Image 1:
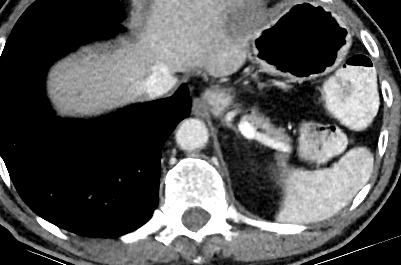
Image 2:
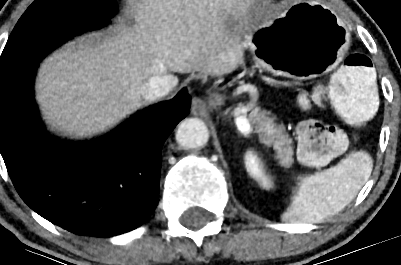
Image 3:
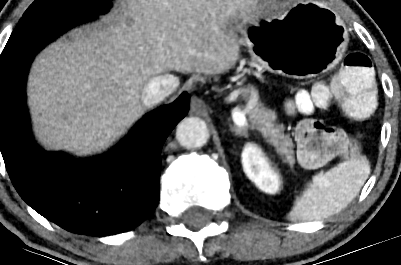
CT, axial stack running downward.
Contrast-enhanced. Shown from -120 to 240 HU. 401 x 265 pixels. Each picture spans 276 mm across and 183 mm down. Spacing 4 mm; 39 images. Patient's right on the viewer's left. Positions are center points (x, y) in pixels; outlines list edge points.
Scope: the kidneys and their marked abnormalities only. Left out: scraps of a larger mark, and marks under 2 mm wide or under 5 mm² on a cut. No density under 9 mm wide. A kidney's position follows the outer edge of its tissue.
The left kidney comes into view on image 2.
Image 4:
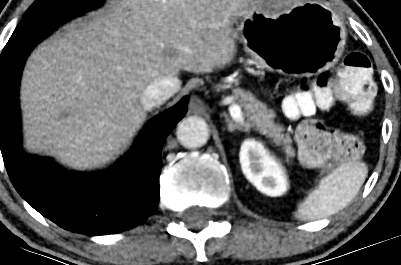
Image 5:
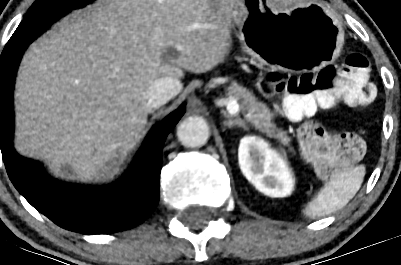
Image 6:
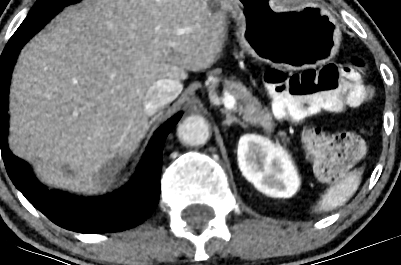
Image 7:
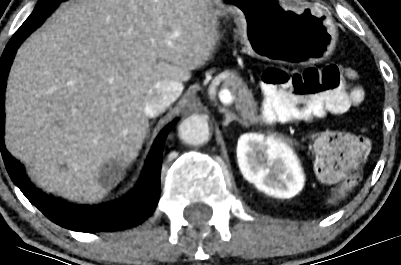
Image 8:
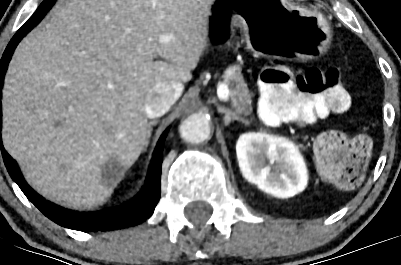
Image 5: left kidney center (267, 166). 5 x 3 mm abnormality of the left kidney, anterior upper pole, on image 4 at center (258, 139).
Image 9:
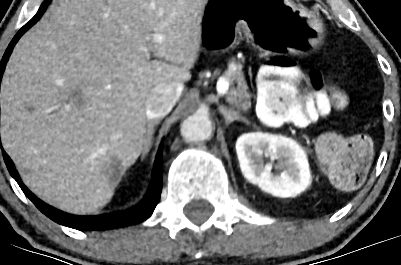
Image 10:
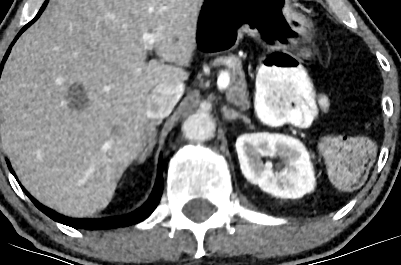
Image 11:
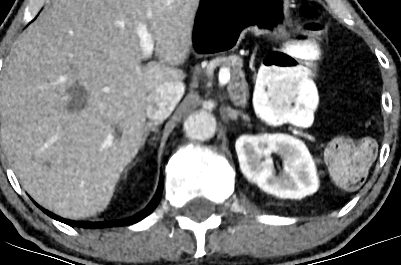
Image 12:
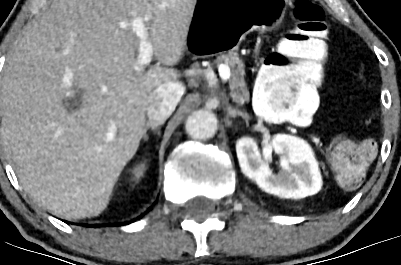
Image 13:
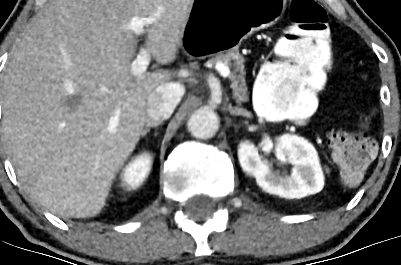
The right kidney comes into view on image 12. Image 12: right kidney center (137, 172) and left kidney center (278, 166). No abnormality is marked on images 9 to 13.
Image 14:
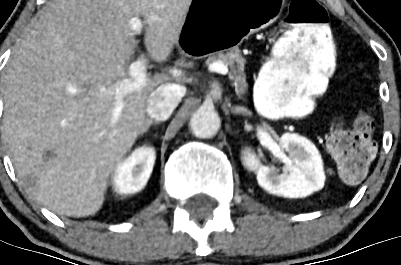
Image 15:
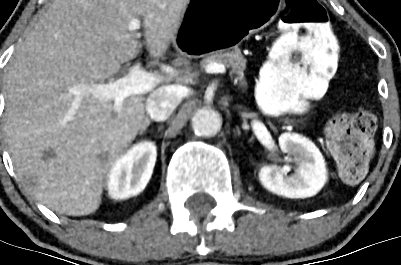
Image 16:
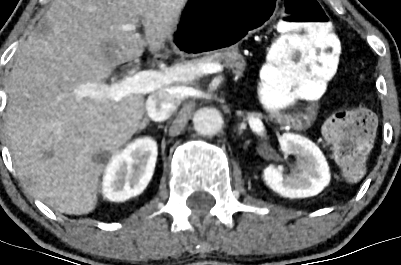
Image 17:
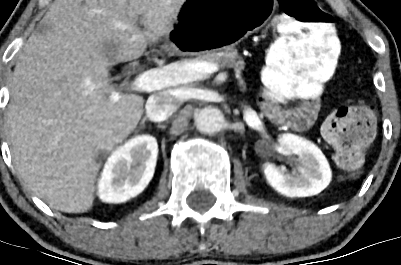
On image 17, right kidney center (128, 169) and left kidney center (297, 165). Images 14 to 17: no abnormality recorded.
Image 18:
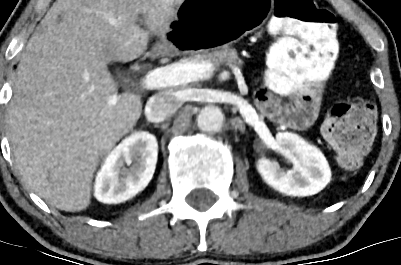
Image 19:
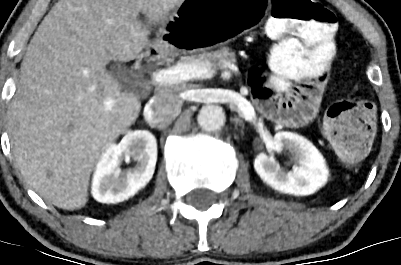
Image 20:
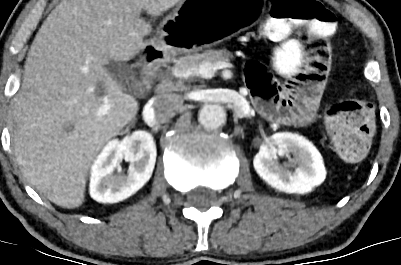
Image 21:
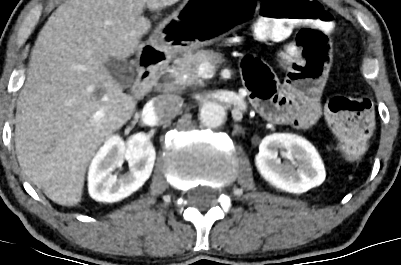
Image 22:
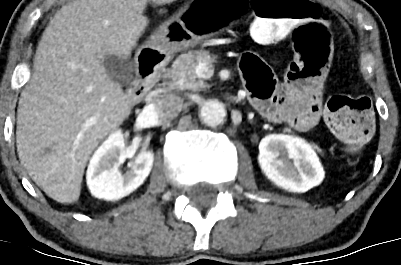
On image 22, right kidney center (120, 165) and left kidney center (291, 163).
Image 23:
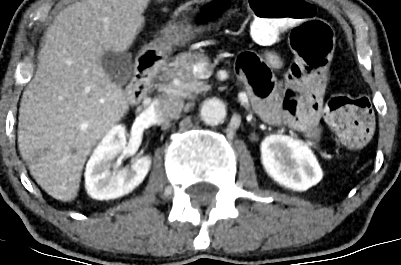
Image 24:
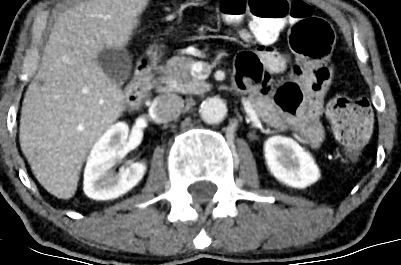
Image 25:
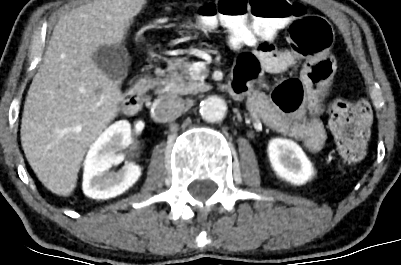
On image 23, right kidney center (117, 162) and left kidney center (291, 163). Images 23 to 25: no abnormality recorded.
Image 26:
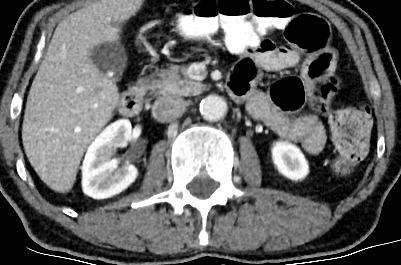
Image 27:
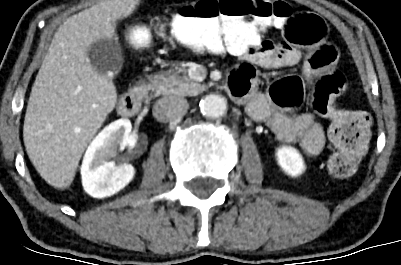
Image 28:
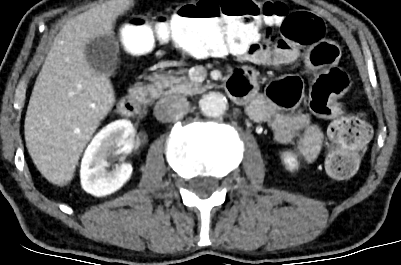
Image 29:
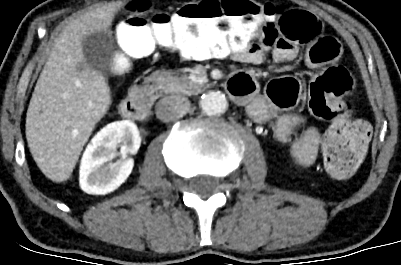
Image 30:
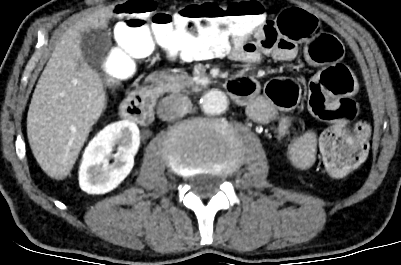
Image 29: right kidney center (110, 157). The left kidney ends on image 28.
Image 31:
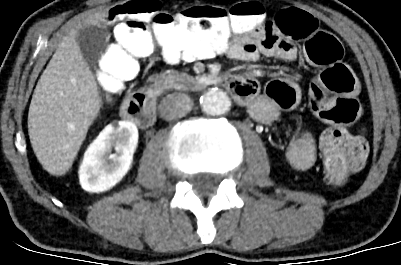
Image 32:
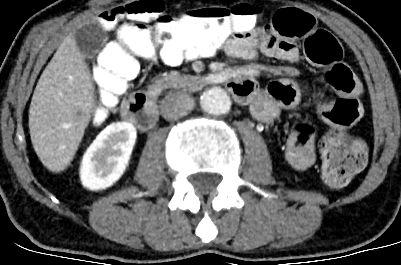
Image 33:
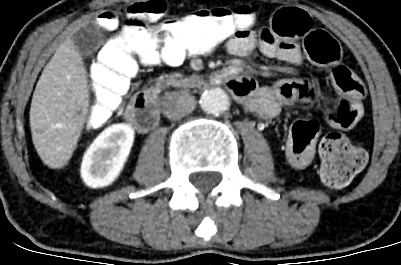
On image 31, right kidney center (108, 155). 7 x 6 mm abnormality of the right kidney, anterior lower pole, on image 31 at center (115, 124).
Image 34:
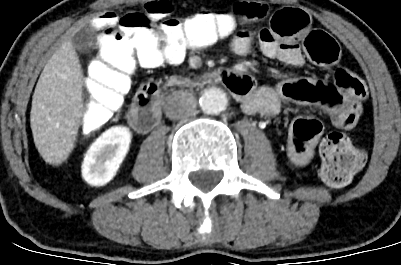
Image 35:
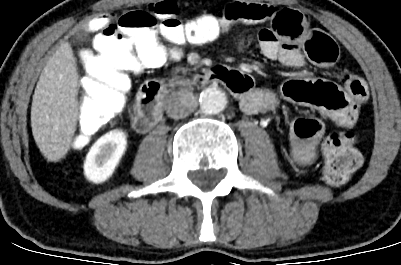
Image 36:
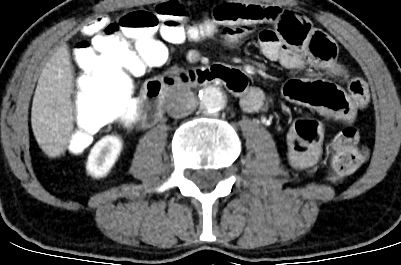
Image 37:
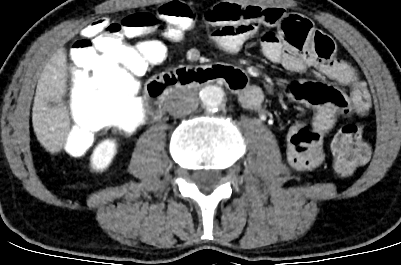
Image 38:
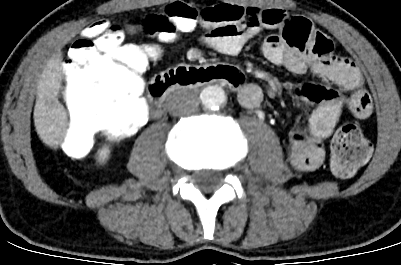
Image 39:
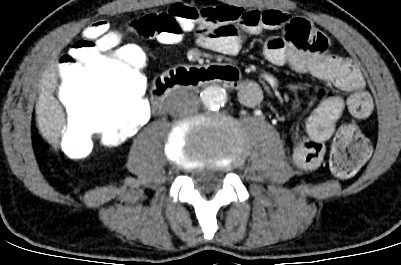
Image 36: right kidney center (104, 156). Images 34 to 39: no abnormality recorded. The right kidney ends on image 38.
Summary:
The right kidney measures about 11 cm from pole to pole (tissue volume about 120 mL), with one marked abnormality seen on these images.
The left kidney measures about 11 cm from pole to pole (tissue volume about 130 mL), with one marked abnormality seen on these images.